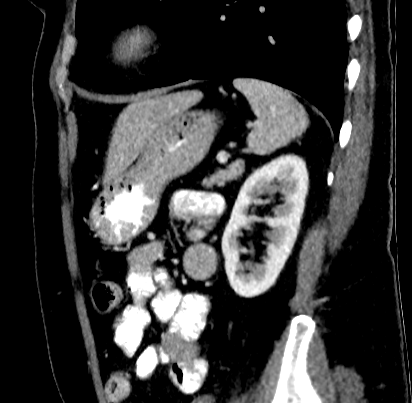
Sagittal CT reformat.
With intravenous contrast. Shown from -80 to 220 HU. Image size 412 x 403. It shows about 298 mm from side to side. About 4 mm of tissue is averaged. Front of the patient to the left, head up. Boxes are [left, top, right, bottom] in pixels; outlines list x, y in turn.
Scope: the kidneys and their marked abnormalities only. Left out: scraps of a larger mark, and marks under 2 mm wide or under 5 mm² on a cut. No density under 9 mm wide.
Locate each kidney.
Left kidney tissue: outline [285, 155, 298, 156, 301, 158, 308, 172, 309, 184, 305, 196, 305, 206, 302, 216, 299, 220, 299, 230, 294, 245, 274, 283, 262, 293, 252, 298, 244, 298, 235, 291, 227, 277, 225, 270, 225, 259, 222, 250, 222, 238, 224, 231, 231, 220, 232, 211, 236, 204, 239, 193, 246, 181, 256, 170, 264, 167, 277, 157].
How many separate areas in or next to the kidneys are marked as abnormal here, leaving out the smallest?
None.
The left kidney shows no marked abnormality here.